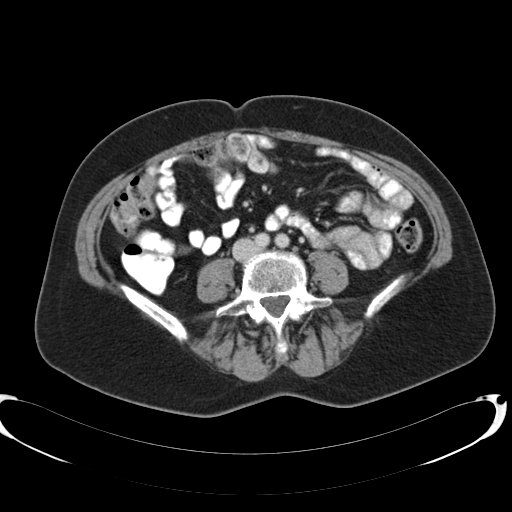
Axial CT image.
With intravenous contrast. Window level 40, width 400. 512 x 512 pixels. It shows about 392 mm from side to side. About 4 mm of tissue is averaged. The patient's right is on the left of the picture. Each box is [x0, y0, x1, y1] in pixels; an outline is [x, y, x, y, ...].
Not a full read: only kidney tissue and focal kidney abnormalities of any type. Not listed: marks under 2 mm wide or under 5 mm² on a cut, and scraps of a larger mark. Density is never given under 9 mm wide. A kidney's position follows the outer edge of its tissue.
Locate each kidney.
No kidney is on this slice, which lies less than 3 cm below the level of the kidneys.
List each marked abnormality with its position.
None.